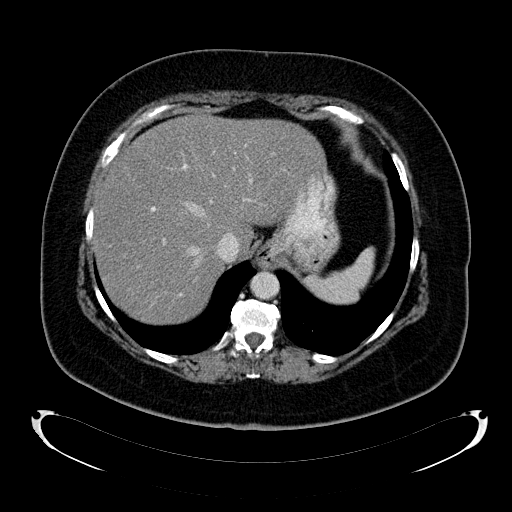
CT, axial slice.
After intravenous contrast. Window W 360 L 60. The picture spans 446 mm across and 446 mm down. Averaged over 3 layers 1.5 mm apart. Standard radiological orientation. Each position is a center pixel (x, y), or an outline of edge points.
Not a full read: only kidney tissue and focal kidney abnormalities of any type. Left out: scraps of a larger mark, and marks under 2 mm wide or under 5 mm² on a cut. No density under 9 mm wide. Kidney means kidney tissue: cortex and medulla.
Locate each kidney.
No kidney is on this slice, which lies roughly 5 cm above the level of the kidneys.
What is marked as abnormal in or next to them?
None.